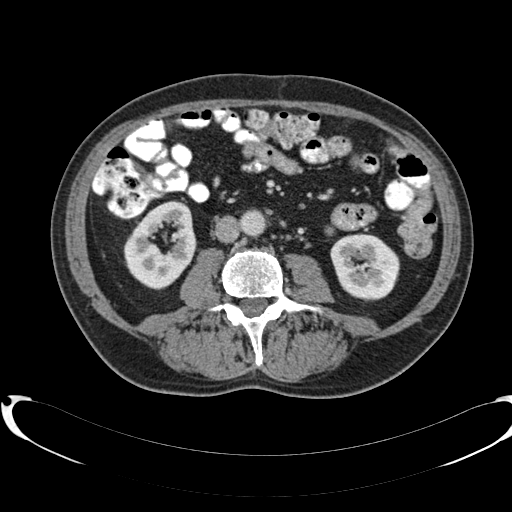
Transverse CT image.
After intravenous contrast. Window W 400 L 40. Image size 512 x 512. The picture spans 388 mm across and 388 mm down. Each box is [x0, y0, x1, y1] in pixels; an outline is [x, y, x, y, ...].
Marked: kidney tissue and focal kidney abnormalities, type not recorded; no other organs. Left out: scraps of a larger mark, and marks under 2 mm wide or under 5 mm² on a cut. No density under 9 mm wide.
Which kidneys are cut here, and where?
Right kidney tissue: outline [168, 202, 178, 202, 189, 208, 191, 212, 191, 217, 193, 218, 193, 231, 195, 243, 197, 244, 197, 247, 195, 248, 194, 255, 191, 258, 189, 265, 183, 270, 176, 280, 172, 284, 166, 286, 165, 288, 154, 289, 150, 288, 149, 286, 146, 286, 142, 282, 137, 280, 129, 271, 127, 262, 125, 261, 124, 248, 129, 236, 133, 233, 135, 228, 143, 221, 145, 216, 154, 208]. Left kidney tissue: outline [354, 235, 375, 236, 376, 238, 383, 241, 386, 245, 388, 245, 399, 257, 399, 276, 397, 277, 395, 286, 387, 296, 378, 298, 377, 300, 366, 300, 365, 298, 352, 296, 351, 294, 346, 292, 340, 285, 331, 259, 331, 249, 333, 248, 336, 241, 345, 238, 346, 236].
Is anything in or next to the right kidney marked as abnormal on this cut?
Yes. Focal lesion of the right kidney, medial part, 6 x 6 mm, at [179, 251, 188, 261].
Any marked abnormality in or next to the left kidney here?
No. The left kidney shows no marked focal lesion here.